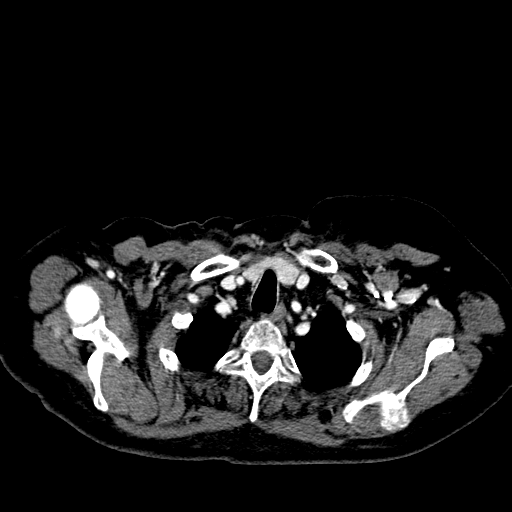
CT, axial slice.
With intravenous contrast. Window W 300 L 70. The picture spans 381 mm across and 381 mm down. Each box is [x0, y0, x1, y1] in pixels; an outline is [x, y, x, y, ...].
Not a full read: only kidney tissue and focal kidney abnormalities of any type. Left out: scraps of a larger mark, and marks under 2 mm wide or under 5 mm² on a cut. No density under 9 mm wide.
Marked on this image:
This slice is about 19 cm above the level of the kidneys and shows no kidney.